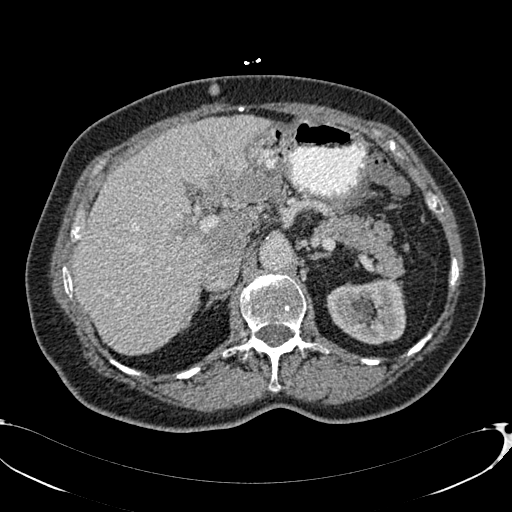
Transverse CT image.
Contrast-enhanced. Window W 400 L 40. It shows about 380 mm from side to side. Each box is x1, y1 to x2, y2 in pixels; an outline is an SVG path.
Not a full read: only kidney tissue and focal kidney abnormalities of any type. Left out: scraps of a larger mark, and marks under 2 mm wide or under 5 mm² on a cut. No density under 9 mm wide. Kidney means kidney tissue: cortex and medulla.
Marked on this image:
The right kidney is not seen on this cut. Left kidney tissue: outline M382 280L395 282L399 285L404 298L405 324L403 332L396 340H387L378 345L367 344L349 335L331 319L327 298L335 290L348 284H368Z, cut through its upper pole.
The left kidney shows no marked focal lesion here.